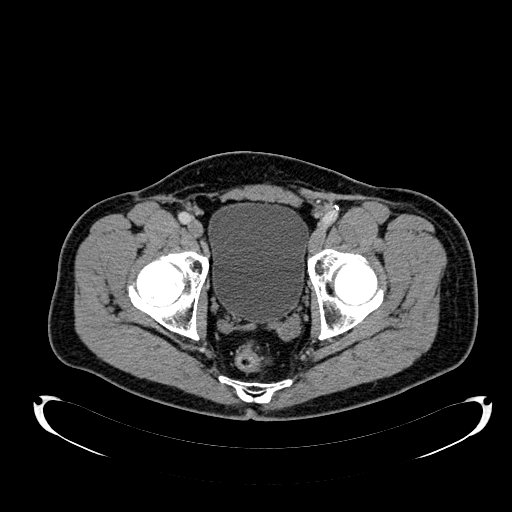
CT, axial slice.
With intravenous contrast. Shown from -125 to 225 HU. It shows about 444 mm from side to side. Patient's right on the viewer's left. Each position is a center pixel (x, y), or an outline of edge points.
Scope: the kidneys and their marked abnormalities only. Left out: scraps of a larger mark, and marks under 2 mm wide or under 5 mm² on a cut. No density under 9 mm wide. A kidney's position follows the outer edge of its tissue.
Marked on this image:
No kidney is on this slice, which lies about 15 cm below the level of the kidneys.